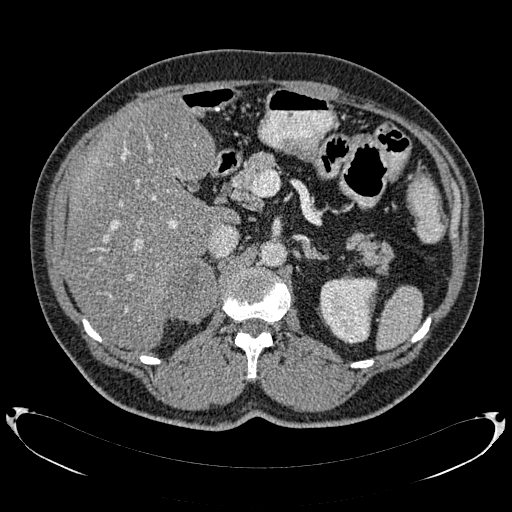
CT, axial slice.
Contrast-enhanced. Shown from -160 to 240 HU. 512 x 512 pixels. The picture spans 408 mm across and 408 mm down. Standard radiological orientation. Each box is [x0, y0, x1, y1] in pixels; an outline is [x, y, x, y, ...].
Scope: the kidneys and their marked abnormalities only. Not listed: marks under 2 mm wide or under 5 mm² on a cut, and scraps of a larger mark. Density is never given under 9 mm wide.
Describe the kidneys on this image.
No right kidney on this image. Left kidney tissue: [318, 277, 378, 345]; the slice crosses its upper pole.
No lesion is recorded in the left kidney on this cut.